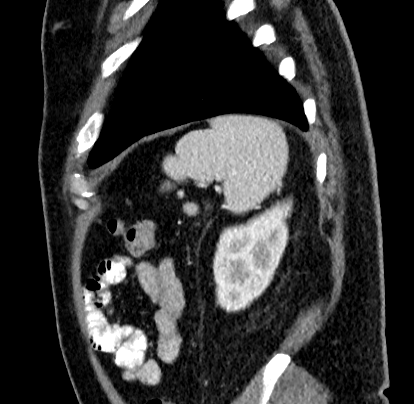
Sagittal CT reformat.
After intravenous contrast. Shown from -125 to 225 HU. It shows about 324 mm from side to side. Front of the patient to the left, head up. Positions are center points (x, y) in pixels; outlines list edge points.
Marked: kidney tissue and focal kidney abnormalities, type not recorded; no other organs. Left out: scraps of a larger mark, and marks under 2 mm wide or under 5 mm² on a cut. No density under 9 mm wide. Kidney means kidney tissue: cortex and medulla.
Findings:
Left kidney tissue: outline (275, 208) (286, 208) (287, 216) (283, 220) (283, 221) (287, 229) (288, 237) (288, 241) (278, 265) (268, 284) (259, 296) (243, 306) (238, 311) (231, 312) (220, 304) (218, 298) (218, 285) (215, 276) (215, 263) (219, 251) (219, 241) (225, 230) (232, 227) (248, 225) (260, 215) (266, 214) (274, 210).
The left kidney shows no marked focal abnormality here.